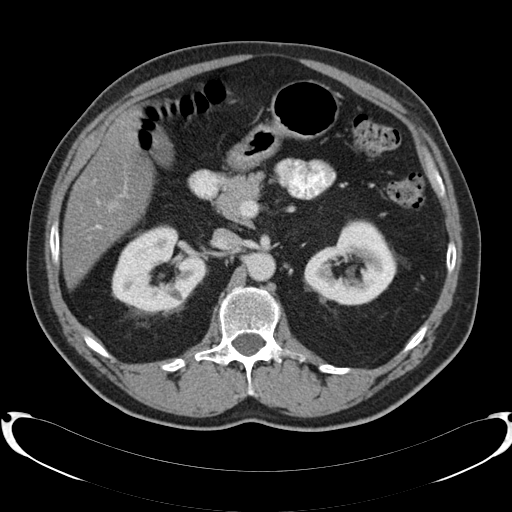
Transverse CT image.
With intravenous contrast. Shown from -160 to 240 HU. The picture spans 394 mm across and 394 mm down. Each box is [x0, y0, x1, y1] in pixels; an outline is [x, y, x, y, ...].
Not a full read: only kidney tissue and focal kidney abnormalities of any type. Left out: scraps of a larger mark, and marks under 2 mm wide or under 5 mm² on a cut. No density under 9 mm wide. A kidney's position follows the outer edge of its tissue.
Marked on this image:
Right kidney tissue: outline [158, 228, 175, 229, 178, 235, 178, 244, 176, 245, 171, 258, 152, 270, 151, 278, 149, 281, 149, 284, 152, 287, 162, 287, 167, 282, 173, 282, 178, 276, 178, 274, 181, 272, 180, 263, 186, 258, 202, 259, 206, 265, 206, 274, 183, 301, 181, 293, 176, 288, 168, 291, 169, 294, 174, 299, 181, 301, 179, 305, 173, 308, 168, 308, 163, 311, 150, 312, 120, 300, 114, 293, 113, 275, 123, 250, 133, 240]. The left renal parenchyma is at [303, 221, 397, 307].
The right kidney has an abnormality of 13 by 8 mm, posteromedial part, at [167, 287, 184, 302].
The left kidney shows no marked abnormality here.